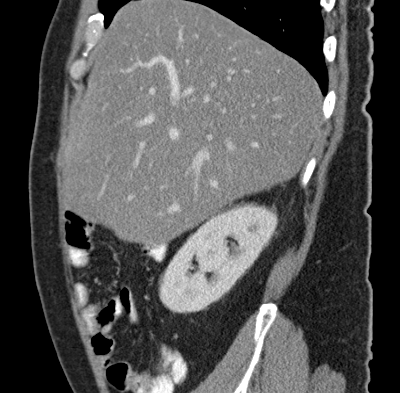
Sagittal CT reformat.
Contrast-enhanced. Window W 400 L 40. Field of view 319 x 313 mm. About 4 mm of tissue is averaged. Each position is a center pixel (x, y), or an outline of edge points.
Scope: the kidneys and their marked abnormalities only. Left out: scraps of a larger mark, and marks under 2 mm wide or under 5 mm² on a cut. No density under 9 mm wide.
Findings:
Right kidney tissue: outline (246, 206) (263, 207) (272, 213) (277, 219) (277, 224) (275, 226) (275, 231) (273, 235) (252, 266) (244, 273) (228, 292) (220, 299) (211, 303) (204, 309) (193, 313) (175, 313) (170, 310) (161, 299) (160, 288) (165, 271) (180, 248) (202, 225) (211, 218) (234, 208).
No focal abnormality is marked in the right kidney on this image.